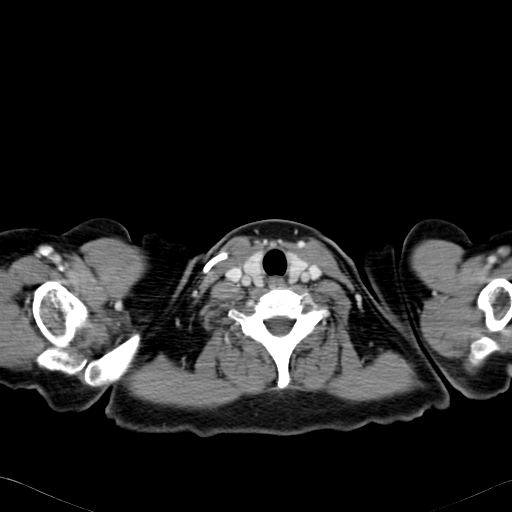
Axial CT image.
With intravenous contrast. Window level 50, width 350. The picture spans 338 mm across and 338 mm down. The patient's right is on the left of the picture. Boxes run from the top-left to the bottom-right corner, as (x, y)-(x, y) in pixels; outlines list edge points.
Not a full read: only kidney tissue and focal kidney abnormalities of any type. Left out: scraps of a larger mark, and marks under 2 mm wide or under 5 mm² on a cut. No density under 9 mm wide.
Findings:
The slice lies above the level of the kidneys, by about 25 cm; no kidney tissue is cut.